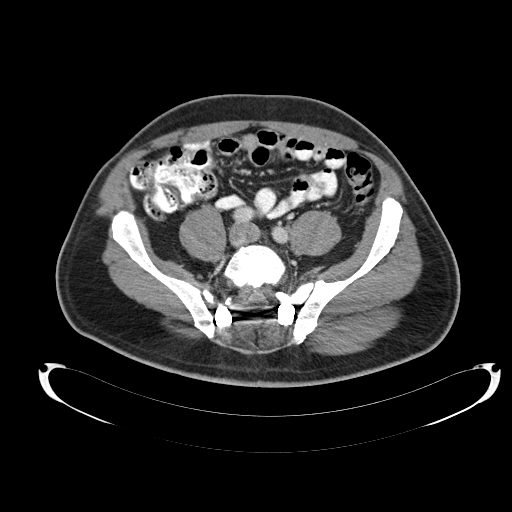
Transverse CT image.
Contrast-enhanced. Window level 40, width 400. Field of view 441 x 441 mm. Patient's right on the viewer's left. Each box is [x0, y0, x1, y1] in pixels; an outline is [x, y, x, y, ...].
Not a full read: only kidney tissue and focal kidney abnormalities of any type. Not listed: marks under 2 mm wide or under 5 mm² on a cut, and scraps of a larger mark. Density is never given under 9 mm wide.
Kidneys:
This slice is about 6 cm below the level of the kidneys and shows no kidney.